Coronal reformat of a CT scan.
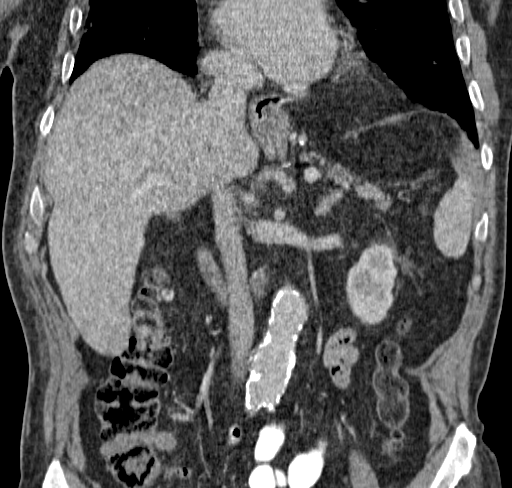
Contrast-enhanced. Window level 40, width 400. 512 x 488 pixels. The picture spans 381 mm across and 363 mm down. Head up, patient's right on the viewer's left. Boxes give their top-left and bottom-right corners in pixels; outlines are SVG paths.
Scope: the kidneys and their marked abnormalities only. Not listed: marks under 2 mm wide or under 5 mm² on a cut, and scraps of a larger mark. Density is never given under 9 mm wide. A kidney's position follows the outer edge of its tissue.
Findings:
The right kidney is not seen on this cut. Left kidney tissue: outline M373 244H387L392 248L394 252L395 269L397 274L394 279V284L392 287L393 301L387 311L385 318L378 323H366L356 316L347 301L349 299V295L346 290V286L351 268L359 261L366 248Z.
No focal abnormality is marked in the left kidney on this image.